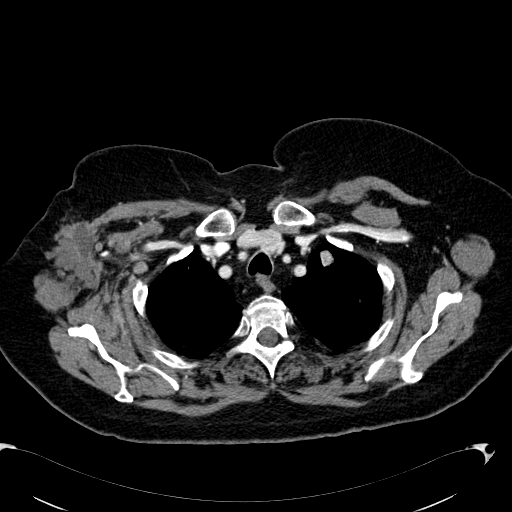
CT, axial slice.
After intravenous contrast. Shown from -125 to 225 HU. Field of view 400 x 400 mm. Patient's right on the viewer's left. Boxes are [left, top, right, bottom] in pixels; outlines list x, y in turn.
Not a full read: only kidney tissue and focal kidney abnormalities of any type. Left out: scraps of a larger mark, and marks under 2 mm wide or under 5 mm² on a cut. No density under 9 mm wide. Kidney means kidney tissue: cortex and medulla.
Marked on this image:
This slice is roughly 22 cm above the level of the kidneys and shows no kidney.